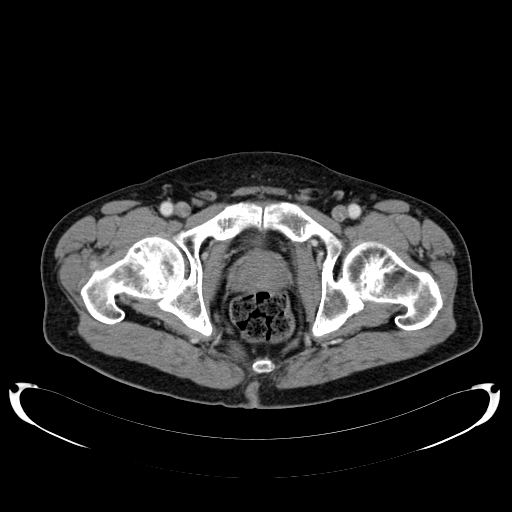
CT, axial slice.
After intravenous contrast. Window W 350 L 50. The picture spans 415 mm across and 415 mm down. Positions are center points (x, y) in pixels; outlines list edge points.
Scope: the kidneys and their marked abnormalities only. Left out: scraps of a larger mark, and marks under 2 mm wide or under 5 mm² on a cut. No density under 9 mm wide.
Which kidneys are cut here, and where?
The slice lies below the level of the kidneys, by roughly 19 cm; no kidney tissue is cut.
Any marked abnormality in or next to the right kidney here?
No.
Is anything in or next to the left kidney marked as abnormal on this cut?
No.